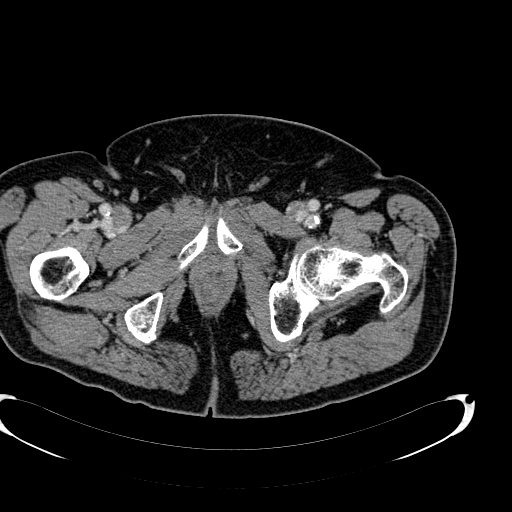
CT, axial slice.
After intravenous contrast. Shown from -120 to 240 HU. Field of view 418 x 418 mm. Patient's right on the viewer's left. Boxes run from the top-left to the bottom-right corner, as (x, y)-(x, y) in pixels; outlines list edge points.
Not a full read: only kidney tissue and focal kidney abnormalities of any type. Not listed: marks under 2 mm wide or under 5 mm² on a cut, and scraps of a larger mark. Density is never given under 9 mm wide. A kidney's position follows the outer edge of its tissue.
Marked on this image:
No kidney is on this slice, which lies roughly 18 cm below the level of the kidneys.